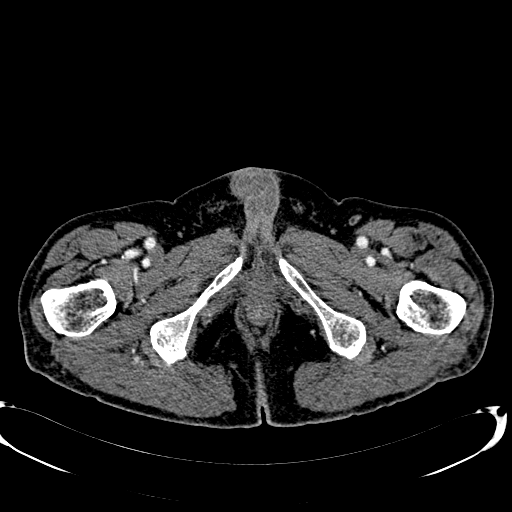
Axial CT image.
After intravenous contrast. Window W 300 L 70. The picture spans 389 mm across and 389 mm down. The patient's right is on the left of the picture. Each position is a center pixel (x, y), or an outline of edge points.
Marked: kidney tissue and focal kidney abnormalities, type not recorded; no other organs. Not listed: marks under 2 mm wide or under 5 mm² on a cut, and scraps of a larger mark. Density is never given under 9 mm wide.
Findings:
The slice lies below the level of the kidney, by about 22 cm; no kidney tissue is cut.